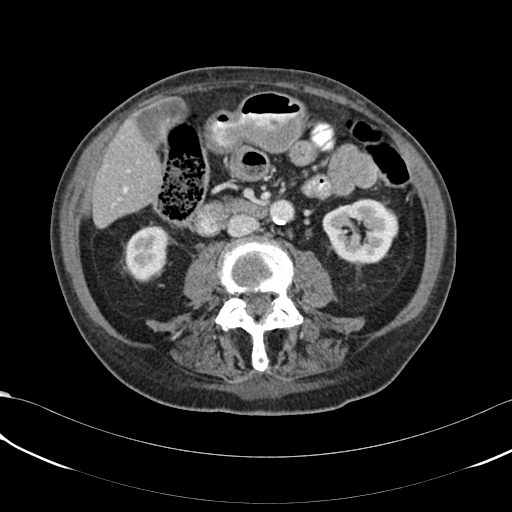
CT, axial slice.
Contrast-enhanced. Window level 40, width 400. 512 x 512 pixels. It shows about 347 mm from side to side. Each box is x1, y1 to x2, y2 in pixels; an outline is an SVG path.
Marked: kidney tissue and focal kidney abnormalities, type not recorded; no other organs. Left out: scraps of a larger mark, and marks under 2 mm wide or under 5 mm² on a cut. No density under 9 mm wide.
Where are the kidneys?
Right kidney tissue: x1=123 y1=224 x2=172 y2=282; the slice crosses its lower pole. Left kidney tissue: x1=321 y1=197 x2=400 y2=266.
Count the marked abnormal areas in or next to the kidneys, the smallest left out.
None.
No focal lesion is recorded in either kidney on this cut.